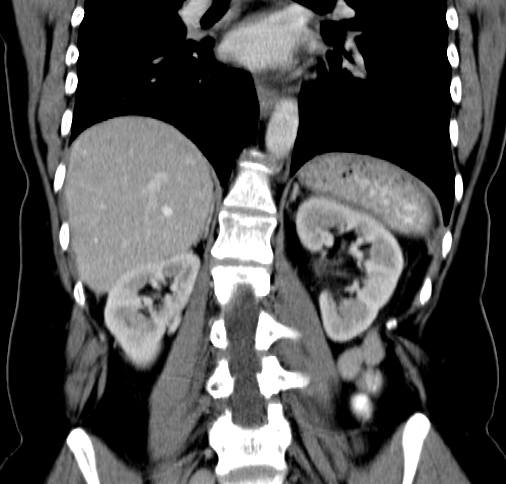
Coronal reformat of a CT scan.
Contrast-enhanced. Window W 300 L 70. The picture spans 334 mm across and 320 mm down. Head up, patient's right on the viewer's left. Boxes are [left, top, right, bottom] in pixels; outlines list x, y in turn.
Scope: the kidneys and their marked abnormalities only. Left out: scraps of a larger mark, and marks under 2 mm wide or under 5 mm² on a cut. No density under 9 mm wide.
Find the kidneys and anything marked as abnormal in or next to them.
The right renal parenchyma is at [102, 252, 202, 369]. Left kidney [294, 196, 406, 345].
No abnormality is recorded in either kidney on this cut.